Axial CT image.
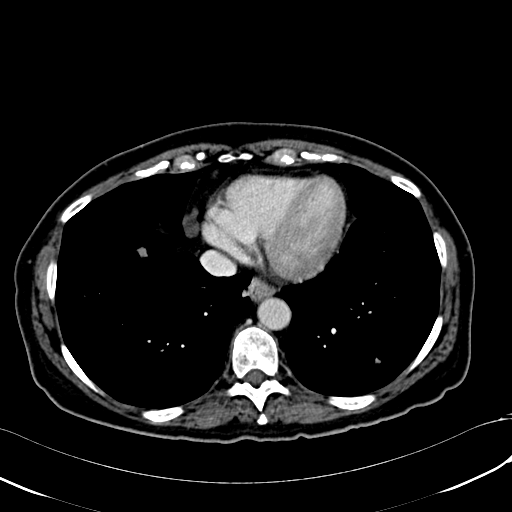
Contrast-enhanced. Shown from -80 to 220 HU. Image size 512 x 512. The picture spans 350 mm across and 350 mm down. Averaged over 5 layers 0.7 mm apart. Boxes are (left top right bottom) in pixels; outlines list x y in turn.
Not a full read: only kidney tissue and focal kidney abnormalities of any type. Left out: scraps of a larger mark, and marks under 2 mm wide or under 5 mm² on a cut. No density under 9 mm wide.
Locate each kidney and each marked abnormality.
No kidney is on this slice, which lies about 7 cm above the level of the kidneys.